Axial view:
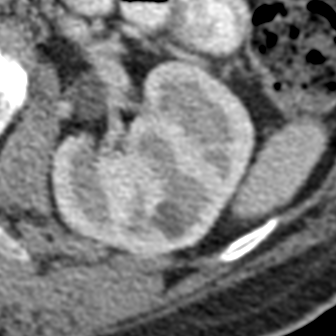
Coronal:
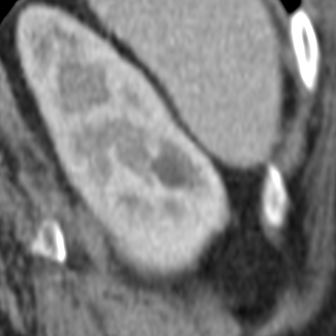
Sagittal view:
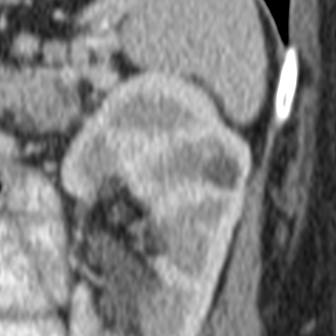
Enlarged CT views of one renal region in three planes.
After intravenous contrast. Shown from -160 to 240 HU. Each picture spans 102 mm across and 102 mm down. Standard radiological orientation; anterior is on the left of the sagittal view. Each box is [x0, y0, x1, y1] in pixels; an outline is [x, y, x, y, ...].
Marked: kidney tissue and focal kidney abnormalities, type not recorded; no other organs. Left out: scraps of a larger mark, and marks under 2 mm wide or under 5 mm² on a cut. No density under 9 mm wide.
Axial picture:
Left kidney tissue: [48, 57, 257, 260], cut through its middle third.
Lesion of the left kidney, posterior part, 13 x 11 mm, at [149, 197, 190, 244]; about 10 HU inside, close to water in density.
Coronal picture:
Left kidney tissue: [13, 0, 232, 279].
Lesion of the left kidney, lateral middle third, 12 x 10 mm, at [150, 150, 188, 193].
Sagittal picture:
Left kidney [57, 69, 255, 335] (partly outside the picture).
Lesion of the left kidney, posterior middle third, 13 x 12 mm, at [199, 150, 243, 196].
The lesion at [149, 197, 190, 244] (axial), [150, 150, 188, 193] (coronal) and [199, 150, 243, 196] (sagittal) is one and the same: left kidney, posterior middle third, 11 x 13 x 13 mm (transverse x AP x craniocaudal).